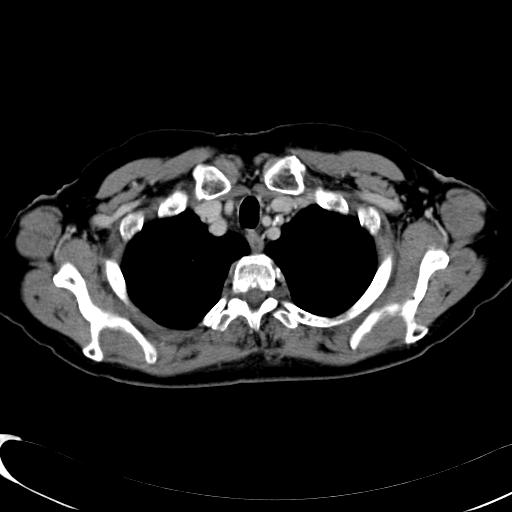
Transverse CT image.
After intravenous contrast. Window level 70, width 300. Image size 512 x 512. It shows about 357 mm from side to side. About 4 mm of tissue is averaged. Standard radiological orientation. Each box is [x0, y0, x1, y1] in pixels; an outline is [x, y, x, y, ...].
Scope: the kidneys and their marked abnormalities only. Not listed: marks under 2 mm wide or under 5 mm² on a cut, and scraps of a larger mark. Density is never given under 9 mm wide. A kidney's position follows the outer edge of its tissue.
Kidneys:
No kidney is on this slice, which lies roughly 23 cm above the level of the kidneys.